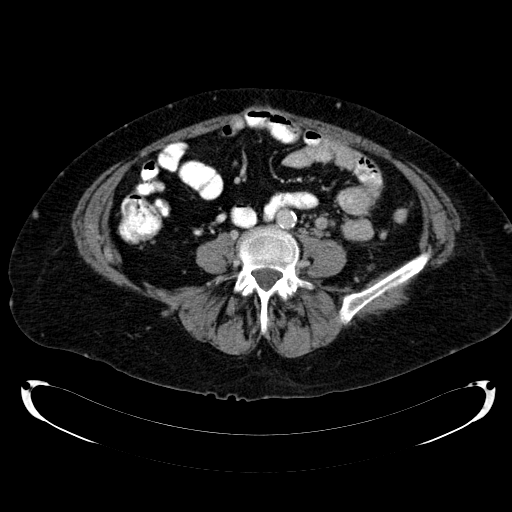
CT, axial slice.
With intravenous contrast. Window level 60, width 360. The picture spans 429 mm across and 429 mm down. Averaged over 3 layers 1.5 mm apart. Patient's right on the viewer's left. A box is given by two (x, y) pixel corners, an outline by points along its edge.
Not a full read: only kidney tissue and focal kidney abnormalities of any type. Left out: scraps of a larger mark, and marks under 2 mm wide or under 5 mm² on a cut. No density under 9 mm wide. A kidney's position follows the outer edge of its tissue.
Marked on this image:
This slice is roughly 3 cm below the level of the kidney and shows no kidney.